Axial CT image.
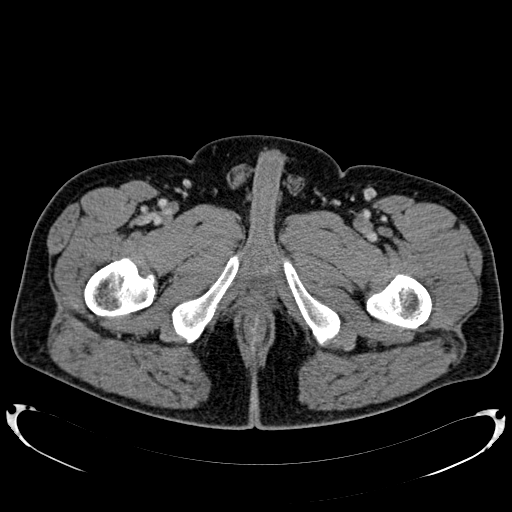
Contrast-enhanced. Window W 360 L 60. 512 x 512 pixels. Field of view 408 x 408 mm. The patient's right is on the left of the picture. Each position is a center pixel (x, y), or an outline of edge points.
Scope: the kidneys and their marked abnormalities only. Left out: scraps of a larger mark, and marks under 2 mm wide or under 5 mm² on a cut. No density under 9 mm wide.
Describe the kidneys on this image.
No kidney is on this slice, which lies about 20 cm below the level of the kidneys.